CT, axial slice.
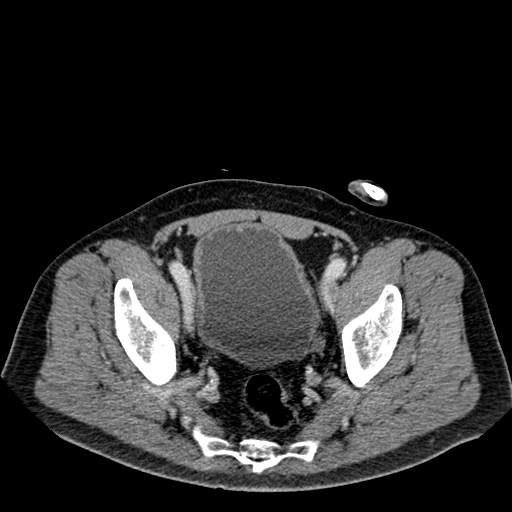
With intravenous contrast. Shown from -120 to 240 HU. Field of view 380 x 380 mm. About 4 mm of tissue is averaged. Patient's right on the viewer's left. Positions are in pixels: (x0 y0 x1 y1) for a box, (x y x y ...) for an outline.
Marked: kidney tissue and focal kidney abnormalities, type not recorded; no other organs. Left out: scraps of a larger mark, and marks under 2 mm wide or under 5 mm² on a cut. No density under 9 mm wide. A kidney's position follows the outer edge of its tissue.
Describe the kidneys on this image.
The slice lies below the level of the kidney, by roughly 12 cm; no kidney tissue is cut.